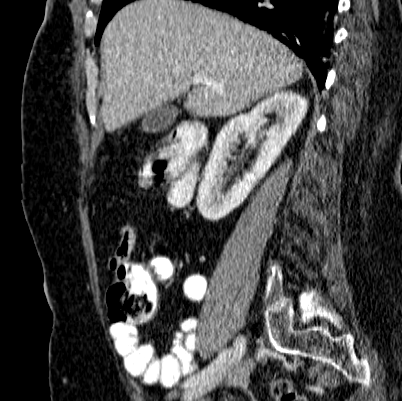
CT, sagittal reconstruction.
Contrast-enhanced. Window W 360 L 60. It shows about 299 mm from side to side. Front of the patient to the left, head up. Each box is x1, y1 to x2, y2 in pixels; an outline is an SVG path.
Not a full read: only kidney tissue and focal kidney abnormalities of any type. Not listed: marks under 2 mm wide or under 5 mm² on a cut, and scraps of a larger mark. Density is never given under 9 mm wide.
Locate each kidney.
Right kidney tissue: outline M281 91H293L295 93H299L306 99L307 110L305 112L303 121L301 122L300 126L281 152L278 159L269 168L264 177L254 185L242 204L234 210H232L229 214L218 222H211L207 220L202 216L198 208V193L200 184L203 180L204 170L206 168L207 163L210 160L219 133L231 119L238 115H245L260 103H262L265 99Z.
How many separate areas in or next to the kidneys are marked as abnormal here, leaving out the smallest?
None.
No focal abnormality is marked in the right kidney on this image.